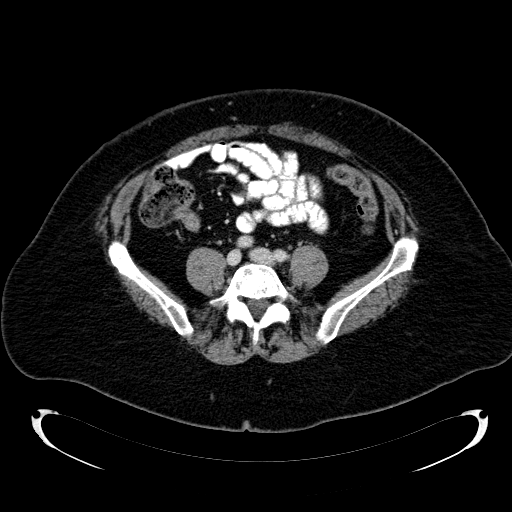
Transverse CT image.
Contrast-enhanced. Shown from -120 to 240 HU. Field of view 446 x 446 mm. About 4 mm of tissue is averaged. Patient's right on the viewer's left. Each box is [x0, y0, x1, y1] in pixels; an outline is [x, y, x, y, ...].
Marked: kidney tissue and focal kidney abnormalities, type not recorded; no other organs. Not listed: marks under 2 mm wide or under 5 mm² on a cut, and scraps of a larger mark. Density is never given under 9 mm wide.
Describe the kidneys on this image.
The slice lies below the level of the kidneys, by about 4 cm; no kidney tissue is cut.